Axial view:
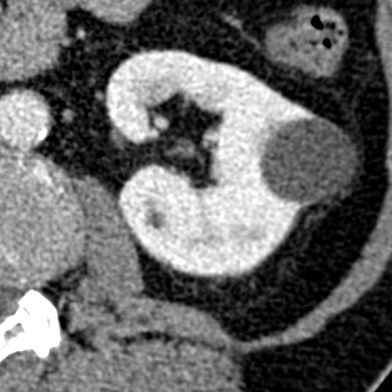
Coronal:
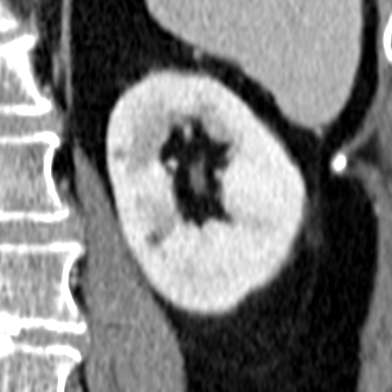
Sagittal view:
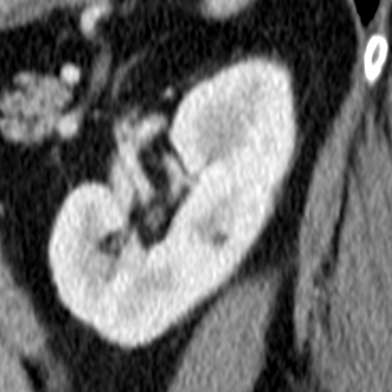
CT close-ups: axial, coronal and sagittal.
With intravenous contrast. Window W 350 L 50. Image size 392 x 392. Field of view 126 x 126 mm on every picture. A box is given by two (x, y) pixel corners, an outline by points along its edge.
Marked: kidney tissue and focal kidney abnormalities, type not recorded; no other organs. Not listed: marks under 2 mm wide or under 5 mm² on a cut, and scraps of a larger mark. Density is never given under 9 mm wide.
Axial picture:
Left kidney tissue: outline (156, 49) (185, 51) (208, 62) (227, 64) (247, 71) (265, 81) (288, 102) (307, 114) (303, 120) (282, 124) (276, 130) (274, 129) (272, 137) (264, 147) (264, 153) (262, 155) (262, 176) (266, 184) (274, 194) (286, 201) (298, 203) (303, 210) (296, 217) (274, 250) (251, 271) (207, 277) (171, 269) (153, 258) (140, 245) (125, 222) (121, 210) (121, 191) (136, 169) (145, 160) (157, 160) (166, 165) (174, 173) (184, 177) (195, 188) (203, 188) (206, 186) (207, 189) (213, 177) (217, 174) (217, 165) (221, 157) (221, 125) (212, 116) (205, 113) (193, 101) (187, 98) (170, 98) (155, 107) (151, 113) (151, 122) (155, 134) (148, 139) (136, 140) (123, 134) (117, 128) (112, 116) (106, 110) (106, 89) (117, 71) (132, 58), cut through its interpolar region.
| Finding | Site and notes | Size | Density | Location |
|---|---|---|---|---|
| focal lesion, left kidney | posteromedial part | 7 x 6 mm | - | (145, 209)-(168, 232) |
| focal lesion, left kidney | lateral part | 30 x 28 mm | average density 5 HU, near water density | (260, 112)-(355, 209) |
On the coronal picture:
The left renal parenchyma is at (103, 68)-(310, 317).
| Finding | Site and notes | Size | Density | Location |
|---|---|---|---|---|
| focal lesion, left kidney | smaller than 5 mm in this plane | - | - | (113, 146)-(127, 160) |
| focal lesion, left kidney | medial part | 6 x 4 mm | - | (145, 230)-(166, 247) |
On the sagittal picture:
The left renal parenchyma is at (45, 55)-(299, 350).
| Finding | Site and notes | Size | Density | Location |
|---|---|---|---|---|
| focal lesion, left kidney | posterior interpolar region | 5 x 4 mm | - | (209, 229)-(229, 247) |
Axial (145, 209)-(168, 232), coronal (145, 230)-(166, 247) and sagittal (209, 229)-(229, 247) show the same focal lesion: left kidney, posteromedial interpolar region, transverse 6 mm, AP 6 mm, craniocaudal 5 mm.